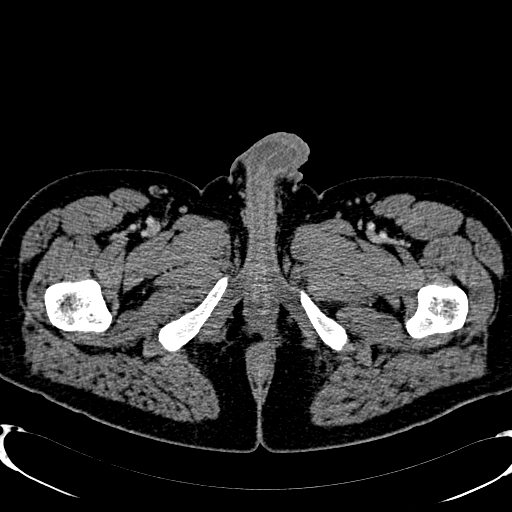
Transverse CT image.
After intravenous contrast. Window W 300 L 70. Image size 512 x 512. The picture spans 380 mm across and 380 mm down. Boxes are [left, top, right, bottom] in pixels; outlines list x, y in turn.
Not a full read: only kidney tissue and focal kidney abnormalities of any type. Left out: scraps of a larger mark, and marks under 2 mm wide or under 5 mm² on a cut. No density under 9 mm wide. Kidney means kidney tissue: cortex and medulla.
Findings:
No kidney is on this slice, which lies about 28 cm below the level of the kidneys.